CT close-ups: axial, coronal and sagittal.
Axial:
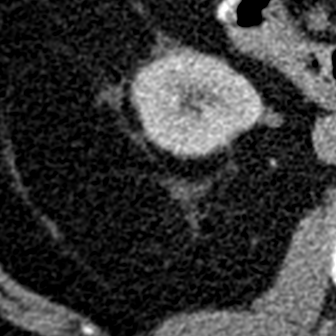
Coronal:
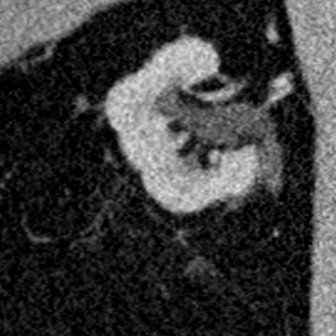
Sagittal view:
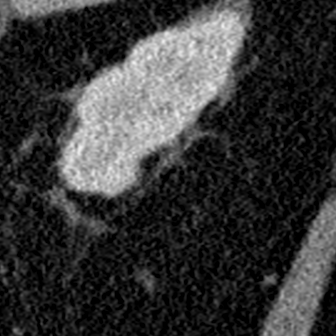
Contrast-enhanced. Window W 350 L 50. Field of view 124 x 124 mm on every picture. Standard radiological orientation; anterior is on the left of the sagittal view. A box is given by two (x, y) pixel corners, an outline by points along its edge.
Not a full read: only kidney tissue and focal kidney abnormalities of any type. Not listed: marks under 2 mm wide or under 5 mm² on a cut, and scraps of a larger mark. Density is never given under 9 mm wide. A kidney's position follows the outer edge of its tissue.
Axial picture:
Right kidney tissue: outline (174, 50) (195, 50) (199, 53) (213, 58) (218, 58) (232, 65) (237, 72) (249, 80) (260, 96) (260, 100) (263, 105) (263, 112) (260, 117) (234, 138) (213, 151) (205, 154) (184, 154) (167, 149) (156, 143) (138, 119) (134, 110) (131, 101) (131, 83) (137, 70) (141, 66), cut through its lower pole.
No focal abnormality is marked in the right kidney on this image.
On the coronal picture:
Right kidney tissue: outline (183, 39) (198, 39) (211, 44) (216, 49) (218, 55) (218, 68) (215, 75) (186, 91) (162, 95) (157, 98) (157, 100) (163, 107) (173, 128) (176, 152) (178, 156) (196, 167) (201, 169) (209, 169) (227, 154) (236, 153) (244, 147) (250, 146) (255, 148) (258, 154) (260, 166) (260, 173) (243, 193) (232, 196) (213, 206) (188, 213) (170, 211) (159, 205) (151, 198) (141, 179) (123, 156) (118, 132) (106, 116) (106, 98) (118, 83) (135, 74) (148, 61) (154, 52) (165, 48) (175, 41).
The right kidney shows no marked focal abnormality here.
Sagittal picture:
Right kidney tissue: outline (217, 9) (229, 11) (239, 17) (243, 36) (240, 54) (226, 83) (203, 109) (199, 116) (167, 149) (155, 152) (143, 163) (140, 171) (120, 195) (112, 198) (79, 194) (70, 191) (63, 183) (60, 176) (60, 165) (65, 145) (80, 123) (80, 97) (88, 84) (109, 68) (125, 61) (130, 51) (142, 39) (156, 33) (186, 25) (208, 12).
The right kidney shows no marked focal abnormality here.